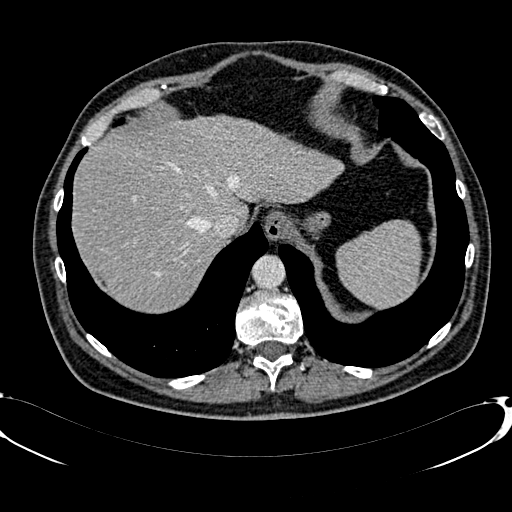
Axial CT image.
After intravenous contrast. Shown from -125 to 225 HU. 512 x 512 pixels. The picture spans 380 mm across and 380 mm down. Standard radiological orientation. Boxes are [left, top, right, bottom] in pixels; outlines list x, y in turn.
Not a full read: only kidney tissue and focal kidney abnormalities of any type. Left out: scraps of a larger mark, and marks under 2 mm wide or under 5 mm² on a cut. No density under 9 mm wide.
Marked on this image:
This slice is less than 3 cm above the level of the kidneys and shows no kidney.